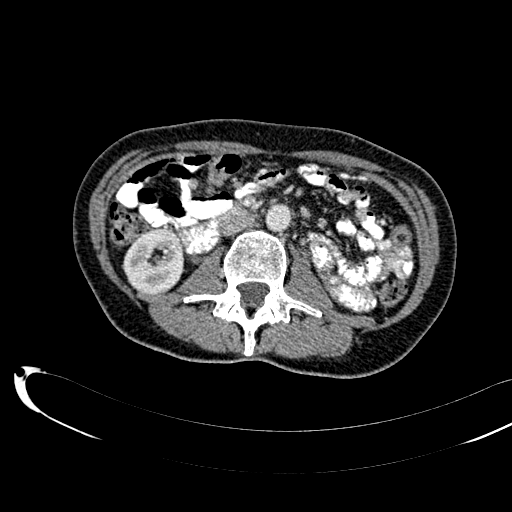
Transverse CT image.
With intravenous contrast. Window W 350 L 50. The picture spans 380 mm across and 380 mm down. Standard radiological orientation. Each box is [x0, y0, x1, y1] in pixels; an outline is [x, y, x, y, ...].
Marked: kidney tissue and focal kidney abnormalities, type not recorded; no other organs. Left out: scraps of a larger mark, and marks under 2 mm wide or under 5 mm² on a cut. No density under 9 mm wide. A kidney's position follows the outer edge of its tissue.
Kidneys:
Right kidney tissue: outline [152, 230, 167, 230, 172, 231, 173, 233, 178, 235, 183, 253, 183, 271, 178, 283, 170, 290, 155, 295, 143, 295, 138, 290, 133, 288, 131, 283, 129, 282, 128, 277, 124, 271, 124, 259, 127, 255, 129, 248, 135, 243, 137, 238, 142, 236, 143, 234, 149, 233]. The left kidney is not seen on this cut.
No focal abnormality is recorded in the right kidney on this cut.